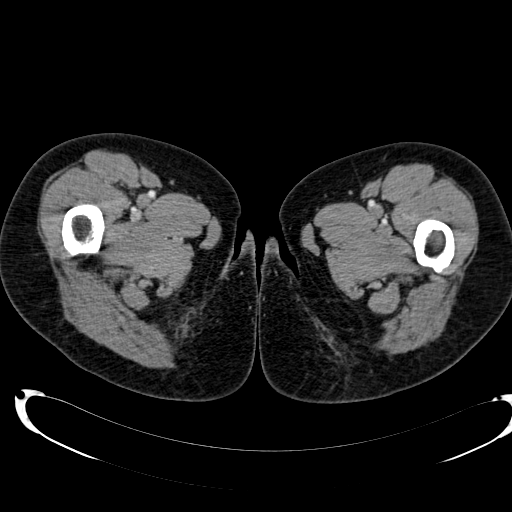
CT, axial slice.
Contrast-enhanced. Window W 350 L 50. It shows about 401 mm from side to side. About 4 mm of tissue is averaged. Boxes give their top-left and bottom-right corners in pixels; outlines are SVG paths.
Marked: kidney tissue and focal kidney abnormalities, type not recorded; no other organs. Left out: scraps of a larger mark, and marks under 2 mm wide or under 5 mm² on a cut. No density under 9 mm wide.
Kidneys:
No kidney is on this slice, which lies about 23 cm below the level of the kidneys.